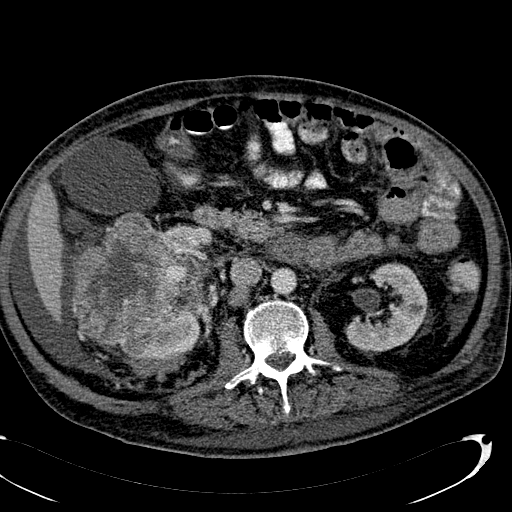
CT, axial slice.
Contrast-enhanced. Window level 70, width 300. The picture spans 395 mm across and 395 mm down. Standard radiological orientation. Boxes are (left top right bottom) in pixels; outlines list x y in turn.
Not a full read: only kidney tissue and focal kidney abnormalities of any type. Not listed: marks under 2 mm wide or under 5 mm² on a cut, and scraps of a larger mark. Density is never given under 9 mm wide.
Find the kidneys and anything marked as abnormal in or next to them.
Right kidney tissue: in three parts, (103 341 129 360), outline (179 297 182 298 188 308 196 314 198 319 199 340 194 351 186 359 182 357 163 359 150 359 144 357 141 352 146 346 154 328 177 314) and outline (177 226 201 227 208 231 210 235 209 243 203 253 189 267 183 262 183 257 179 249 153 229 154 227 163 232). Left kidney tissue: outline (385 264 402 264 403 266 410 268 415 273 417 279 423 286 428 298 428 306 426 309 425 319 423 324 417 330 415 336 404 345 394 347 390 350 381 351 380 353 376 353 375 351 360 350 357 347 351 345 349 339 347 338 347 325 359 318 363 323 364 321 368 321 372 324 385 325 388 322 391 315 389 307 390 305 398 306 401 304 402 301 402 298 389 285 375 283 376 270 384 266); the slice crosses its mid portion.
The right kidney has a lesion of 128 by 92 mm, outline (126 213 140 213 145 216 150 221 153 228 157 232 179 248 183 256 183 261 188 266 188 282 186 288 178 300 179 305 177 315 160 324 154 329 146 347 141 353 145 357 151 359 183 357 184 362 176 370 170 370 166 373 152 376 149 378 136 375 128 367 127 355 124 348 120 344 99 344 90 338 83 336 80 333 78 321 73 312 72 307 75 284 73 273 73 263 75 256 87 247 99 245 102 241 105 230 112 226 121 215); about 50 HU inside, lower than the kidney tissue beside it (about 85 HU). The left kidney has a lesion of 9 by 6 mm, lateral part, at (410 303 424 313).
Impression: two marked lesions on this image, the largest 128 by 92 mm on the right.